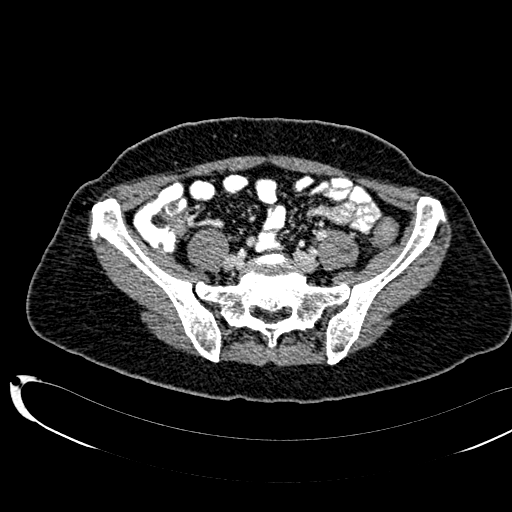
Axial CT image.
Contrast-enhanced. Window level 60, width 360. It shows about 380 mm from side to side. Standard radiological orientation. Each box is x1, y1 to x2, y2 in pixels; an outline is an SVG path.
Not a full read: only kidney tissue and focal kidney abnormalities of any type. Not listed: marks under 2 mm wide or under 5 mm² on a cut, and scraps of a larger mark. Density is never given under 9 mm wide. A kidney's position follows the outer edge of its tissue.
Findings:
No kidney is on this slice, which lies roughly 6 cm below the level of the kidneys.